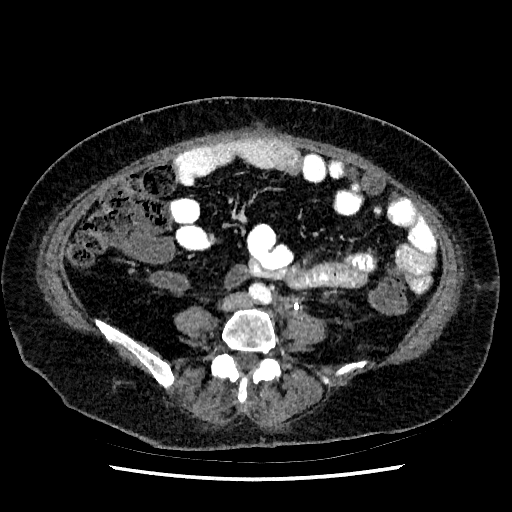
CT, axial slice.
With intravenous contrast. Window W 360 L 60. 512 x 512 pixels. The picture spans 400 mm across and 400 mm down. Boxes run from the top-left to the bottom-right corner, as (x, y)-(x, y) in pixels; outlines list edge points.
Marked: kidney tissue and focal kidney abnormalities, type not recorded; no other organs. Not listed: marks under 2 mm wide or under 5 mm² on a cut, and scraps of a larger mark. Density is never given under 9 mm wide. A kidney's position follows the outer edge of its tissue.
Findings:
No kidney is on this slice, which lies less than 3 cm below the level of the kidneys.